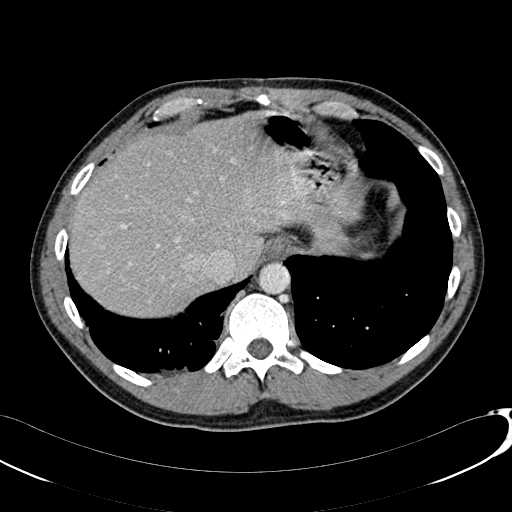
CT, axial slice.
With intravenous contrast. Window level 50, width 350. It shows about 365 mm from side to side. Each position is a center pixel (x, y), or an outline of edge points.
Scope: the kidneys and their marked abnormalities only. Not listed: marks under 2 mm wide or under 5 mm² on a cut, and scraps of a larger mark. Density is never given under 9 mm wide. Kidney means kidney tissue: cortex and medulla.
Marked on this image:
This slice is roughly 4 cm above the level of the kidneys and shows no kidney.